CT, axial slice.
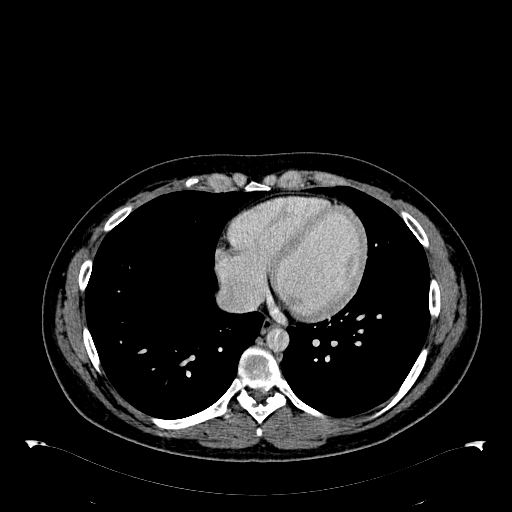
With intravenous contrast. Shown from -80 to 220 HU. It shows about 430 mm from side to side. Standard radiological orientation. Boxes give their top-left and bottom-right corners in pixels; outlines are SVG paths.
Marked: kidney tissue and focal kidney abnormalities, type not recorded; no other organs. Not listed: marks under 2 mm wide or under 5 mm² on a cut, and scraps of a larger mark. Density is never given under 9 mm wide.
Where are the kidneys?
This slice is about 9 cm above the level of the kidneys and shows no kidney.
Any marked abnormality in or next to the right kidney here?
No.
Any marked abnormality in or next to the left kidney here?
No.